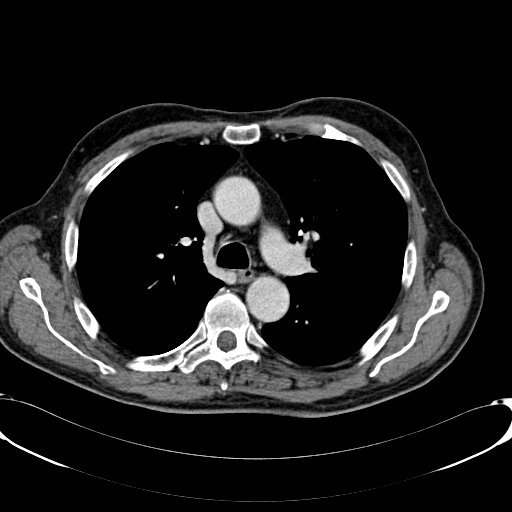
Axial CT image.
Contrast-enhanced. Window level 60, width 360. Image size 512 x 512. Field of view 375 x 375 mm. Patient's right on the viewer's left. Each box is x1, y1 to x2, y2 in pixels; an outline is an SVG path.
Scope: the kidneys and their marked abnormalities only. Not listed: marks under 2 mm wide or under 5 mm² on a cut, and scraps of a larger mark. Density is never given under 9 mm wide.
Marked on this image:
This slice is roughly 18 cm above the level of the kidneys and shows no kidney.